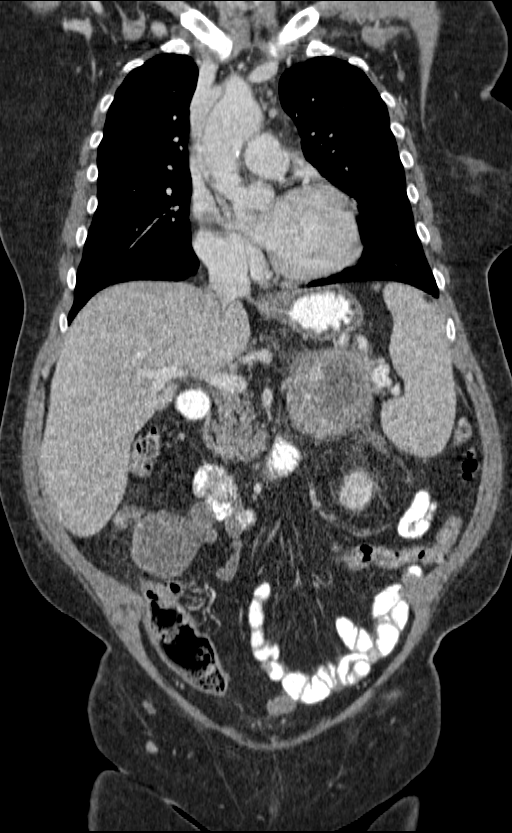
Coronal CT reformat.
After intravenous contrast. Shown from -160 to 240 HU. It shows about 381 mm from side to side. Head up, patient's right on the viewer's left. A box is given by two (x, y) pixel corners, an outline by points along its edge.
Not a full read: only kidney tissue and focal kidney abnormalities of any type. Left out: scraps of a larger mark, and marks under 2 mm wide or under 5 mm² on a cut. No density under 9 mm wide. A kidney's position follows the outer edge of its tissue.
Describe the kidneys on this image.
No right kidney on this image. Left kidney tissue: outline (353, 470) (363, 470) (365, 472) (368, 472) (374, 484) (374, 491) (372, 493) (371, 500) (367, 506) (359, 512) (348, 510) (339, 502) (339, 490) (341, 484) (344, 481) (345, 476).
Mass next to the left kidney, 68 x 60 mm, outline (324, 349) (338, 349) (340, 351) (345, 351) (355, 357) (359, 361) (365, 373) (371, 394) (366, 406) (365, 415) (362, 417) (358, 425) (350, 427) (345, 433) (342, 433) (337, 436) (337, 439) (318, 439) (313, 433) (307, 431) (296, 421) (291, 411) (288, 397) (288, 391) (296, 375) (299, 373) (300, 367) (304, 365) (305, 359) (312, 353) (316, 351) (322, 351); more likely adrenal than renal; average density 50 HU.